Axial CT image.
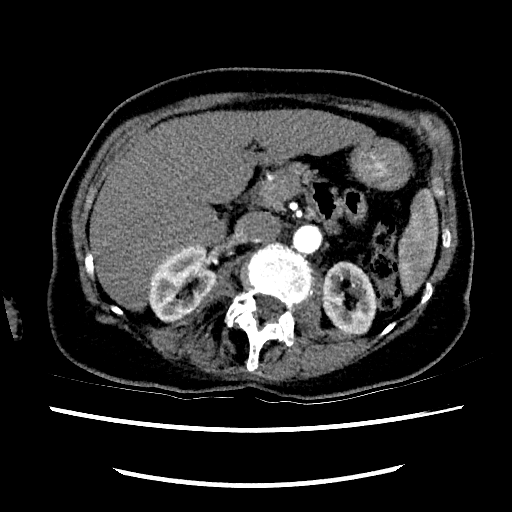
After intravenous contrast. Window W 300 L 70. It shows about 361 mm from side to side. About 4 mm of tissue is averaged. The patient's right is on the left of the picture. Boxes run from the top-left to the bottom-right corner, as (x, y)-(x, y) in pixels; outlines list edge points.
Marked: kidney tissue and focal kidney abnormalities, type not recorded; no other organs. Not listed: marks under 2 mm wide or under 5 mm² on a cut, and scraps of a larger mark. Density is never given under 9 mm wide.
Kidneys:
Right kidney tissue: outline (189, 248) (203, 248) (205, 250) (205, 268) (208, 271) (213, 272) (215, 274) (213, 285) (204, 297) (202, 302) (193, 311) (180, 319) (177, 319) (177, 321) (163, 321) (156, 314) (150, 304) (151, 278) (159, 268) (174, 254). Left kidney tissue: outline (341, 262) (352, 263) (368, 277) (376, 297) (376, 314) (373, 318) (370, 328) (362, 334) (352, 334) (340, 329) (330, 319) (325, 309) (324, 283) (327, 273) (333, 267).
No focal lesion is recorded in either kidney on this cut.